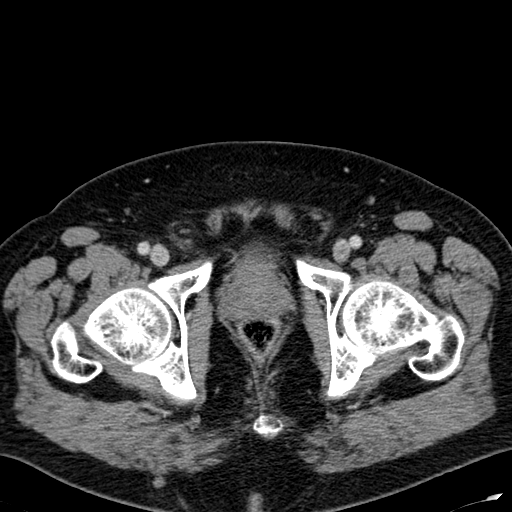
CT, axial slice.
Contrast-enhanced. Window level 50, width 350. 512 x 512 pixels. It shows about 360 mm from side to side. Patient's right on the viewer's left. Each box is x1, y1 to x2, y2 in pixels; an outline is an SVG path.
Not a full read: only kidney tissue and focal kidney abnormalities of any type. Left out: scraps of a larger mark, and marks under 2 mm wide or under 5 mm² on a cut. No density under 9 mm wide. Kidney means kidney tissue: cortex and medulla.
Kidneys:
This slice is roughly 20 cm below the level of the kidneys and shows no kidney.